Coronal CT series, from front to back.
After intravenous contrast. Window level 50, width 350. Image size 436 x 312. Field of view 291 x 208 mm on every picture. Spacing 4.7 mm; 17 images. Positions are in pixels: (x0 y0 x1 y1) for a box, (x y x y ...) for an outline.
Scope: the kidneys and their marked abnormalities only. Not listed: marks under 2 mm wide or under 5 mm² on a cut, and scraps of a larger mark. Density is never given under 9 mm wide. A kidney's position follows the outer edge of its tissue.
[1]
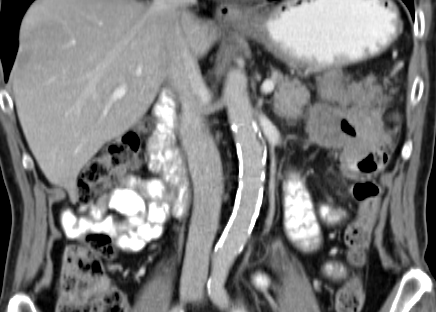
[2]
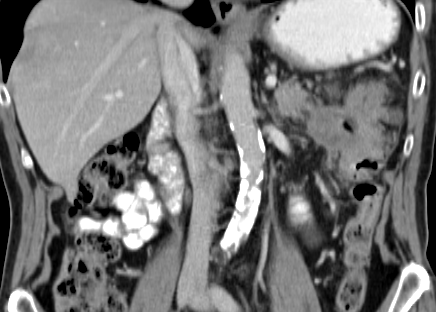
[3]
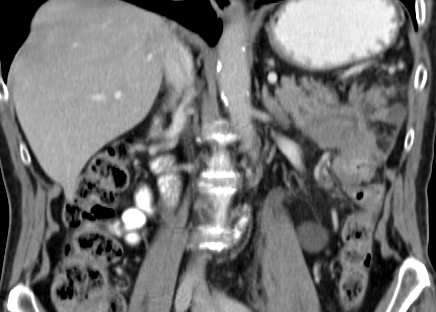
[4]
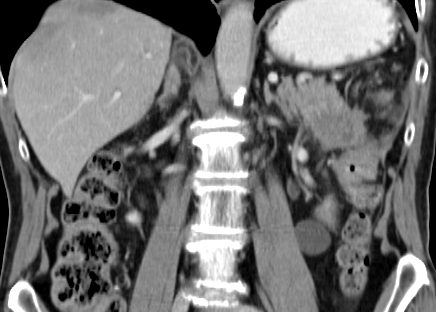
The left kidney comes into view on image 4. On image 4, left kidney (315 196 337 233). The left kidney shows an abnormality that goes on past image 4.
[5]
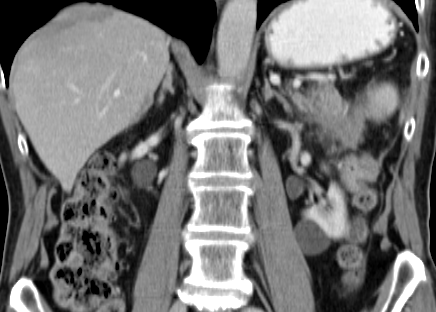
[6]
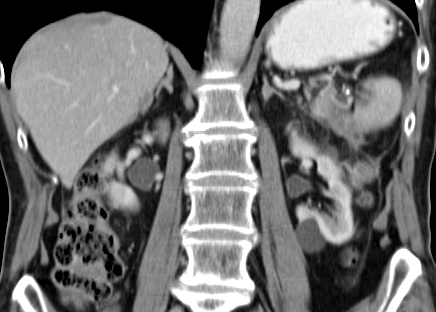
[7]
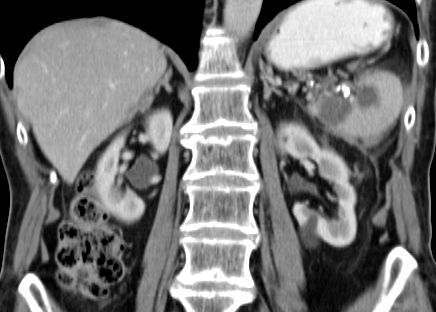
Right kidney: first seen on image 6. On image 7, left kidney outline (287 124 297 125 303 130 307 131 319 144 336 154 347 165 349 172 349 180 356 192 355 213 357 229 356 235 351 244 347 245 342 249 335 248 328 243 323 243 320 241 320 237 315 230 318 223 318 218 316 216 310 216 302 227 297 222 294 212 294 205 296 203 301 202 310 209 313 209 330 219 338 209 338 203 336 188 322 175 317 163 314 160 308 157 292 157 287 152 282 152 279 149 278 132 283 126). Abnormality of the left kidney, anteromedial lower pole, 26 mm, seen from image 2 to 7; on image 4 it is at (293 219 332 257); average density 10 HU, near water density, hypodense to the adjacent parenchyma (50 HU).
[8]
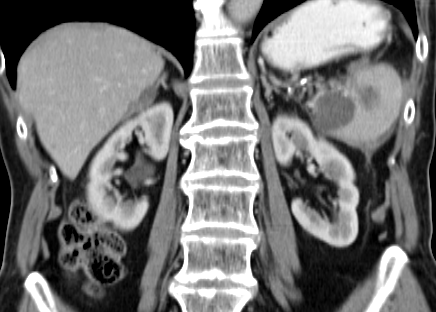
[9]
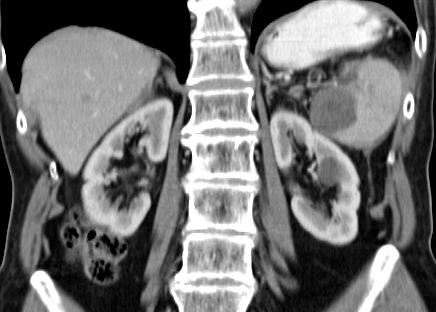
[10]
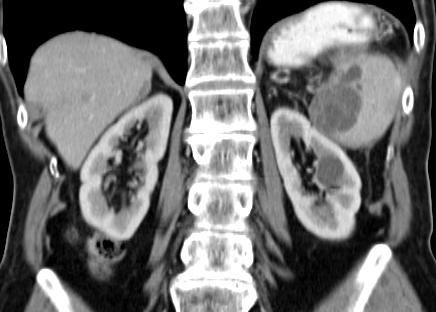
On image 9, right kidney (81 97 175 240) and left kidney outline (278 110 288 111 304 119 313 130 332 141 351 160 354 165 359 177 360 205 357 210 357 235 349 243 335 245 325 240 319 240 312 236 297 219 291 207 292 192 295 189 299 190 311 202 314 207 322 209 329 214 332 211 333 203 338 196 339 188 336 185 336 180 340 169 340 164 338 160 332 155 324 156 320 163 317 164 314 158 302 146 297 145 295 148 293 161 290 168 287 171 281 169 279 166 279 161 275 156 270 132 271 119). An abnormality on the left continues beyond image 10.
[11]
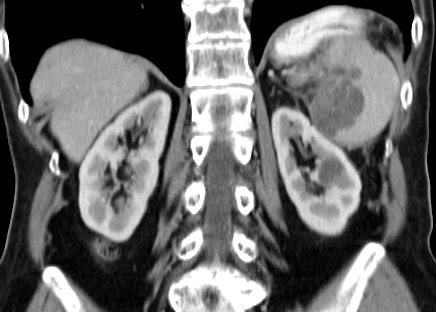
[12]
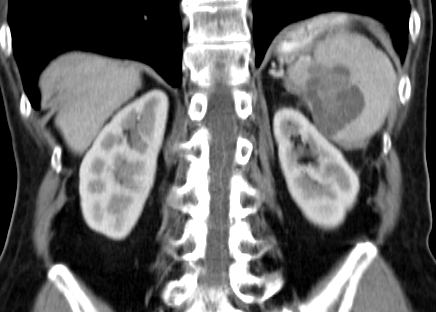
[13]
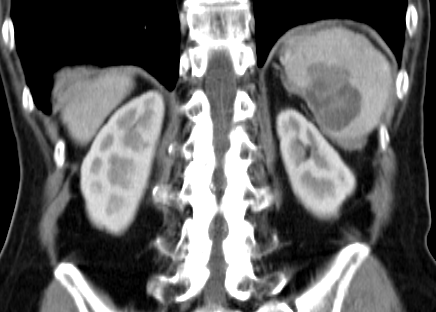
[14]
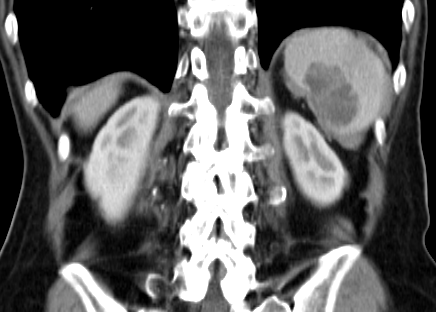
On image 14, right kidney (83 94 161 223) and left kidney (280 109 349 207). 22 mm abnormality of the left kidney, interpolar region, on images 9 to 12, widest on image 10 at (316 154 345 187); average density 20 HU, near water density.
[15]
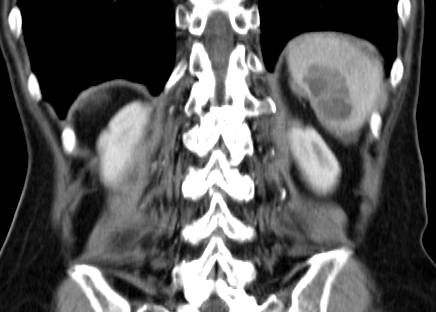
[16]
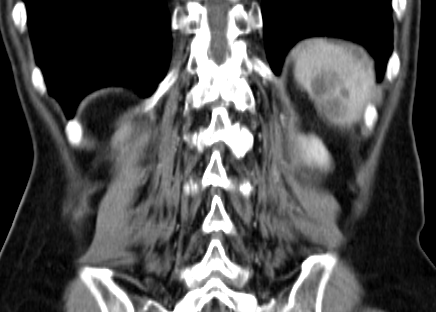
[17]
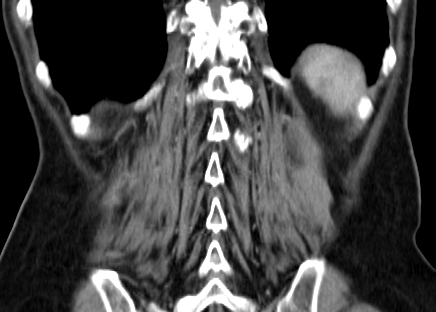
Images 15 to 17: no abnormality recorded. The left kidney ends on image 16. The right kidney ends on image 16.
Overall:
Right kidney: about 10.5 cm long, about 110 mL of kidney tissue.
Left kidney: about 10.5 cm long, about 100 mL of kidney tissue, two marked abnormalities.